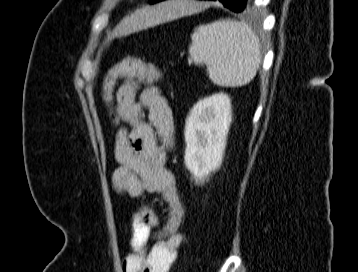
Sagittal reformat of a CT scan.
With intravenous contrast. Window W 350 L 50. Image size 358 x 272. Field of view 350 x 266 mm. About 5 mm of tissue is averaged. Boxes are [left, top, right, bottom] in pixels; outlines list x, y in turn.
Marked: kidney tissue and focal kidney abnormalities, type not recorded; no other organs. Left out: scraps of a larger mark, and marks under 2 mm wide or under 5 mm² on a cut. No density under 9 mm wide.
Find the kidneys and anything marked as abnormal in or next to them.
Left kidney tissue: outline [219, 93, 226, 94, 230, 101, 231, 108, 231, 123, 226, 135, 225, 147, 223, 150, 223, 159, 220, 166, 206, 180, 197, 181, 192, 175, 186, 163, 187, 121, 192, 109, 198, 102].
The left kidney shows no marked lesion here.